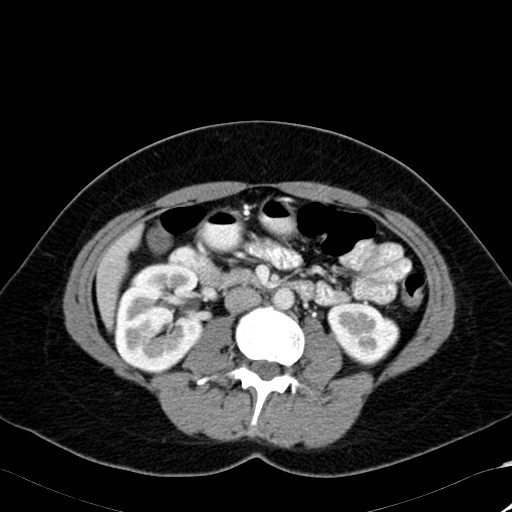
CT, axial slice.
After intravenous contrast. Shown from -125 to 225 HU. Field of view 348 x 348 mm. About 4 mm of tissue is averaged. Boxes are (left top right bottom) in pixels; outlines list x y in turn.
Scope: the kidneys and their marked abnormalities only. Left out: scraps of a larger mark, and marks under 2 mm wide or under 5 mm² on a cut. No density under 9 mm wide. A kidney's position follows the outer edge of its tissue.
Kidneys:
Right kidney (114 262 204 374), cut through its interpolar region. Left kidney tissue: (326 302 401 366), cut through its lower pole.
No focal abnormality is marked in either kidney on this image.